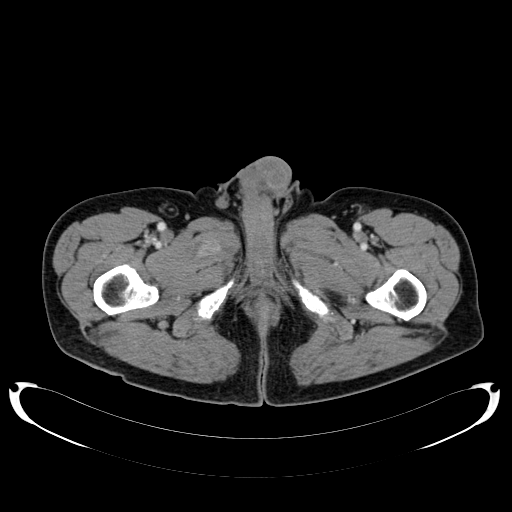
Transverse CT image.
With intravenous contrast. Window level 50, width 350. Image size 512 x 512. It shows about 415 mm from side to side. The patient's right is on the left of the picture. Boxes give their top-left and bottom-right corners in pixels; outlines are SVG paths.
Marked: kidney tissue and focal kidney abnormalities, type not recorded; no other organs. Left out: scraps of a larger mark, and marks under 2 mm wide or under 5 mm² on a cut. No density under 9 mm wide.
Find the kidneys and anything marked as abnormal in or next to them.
No kidney is on this slice, which lies roughly 25 cm below the level of the kidneys.